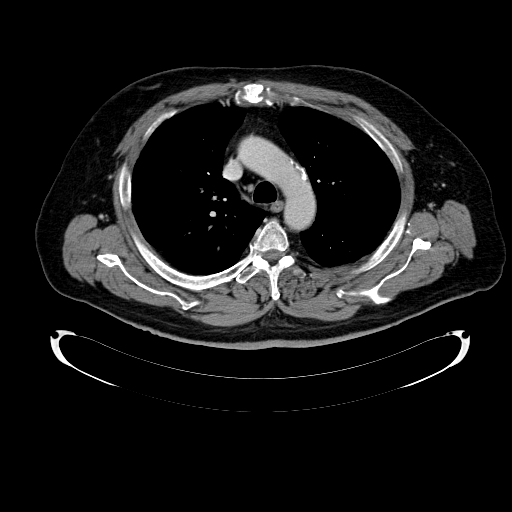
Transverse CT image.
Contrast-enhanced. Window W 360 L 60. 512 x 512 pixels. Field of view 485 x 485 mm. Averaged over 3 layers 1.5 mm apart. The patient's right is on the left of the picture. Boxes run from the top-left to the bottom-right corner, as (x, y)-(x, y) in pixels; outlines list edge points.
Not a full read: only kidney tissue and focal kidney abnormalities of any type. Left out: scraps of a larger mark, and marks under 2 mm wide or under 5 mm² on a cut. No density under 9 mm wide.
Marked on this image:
No kidney is on this slice, which lies roughly 20 cm above the level of the kidneys.